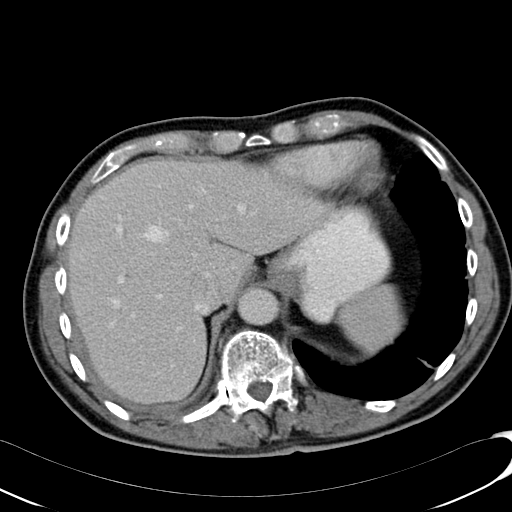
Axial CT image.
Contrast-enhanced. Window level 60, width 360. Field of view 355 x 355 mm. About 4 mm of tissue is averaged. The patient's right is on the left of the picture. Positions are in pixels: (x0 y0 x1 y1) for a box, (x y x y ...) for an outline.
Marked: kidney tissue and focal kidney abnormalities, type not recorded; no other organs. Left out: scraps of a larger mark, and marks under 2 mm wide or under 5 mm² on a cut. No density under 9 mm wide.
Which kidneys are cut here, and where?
No kidney is on this slice, which lies less than 3 cm above the level of the kidneys.
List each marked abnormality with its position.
None.